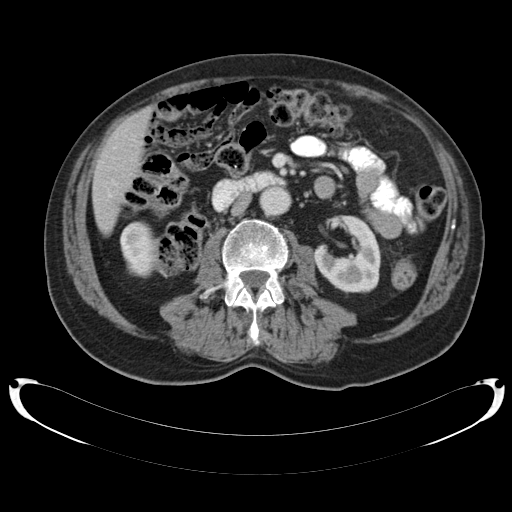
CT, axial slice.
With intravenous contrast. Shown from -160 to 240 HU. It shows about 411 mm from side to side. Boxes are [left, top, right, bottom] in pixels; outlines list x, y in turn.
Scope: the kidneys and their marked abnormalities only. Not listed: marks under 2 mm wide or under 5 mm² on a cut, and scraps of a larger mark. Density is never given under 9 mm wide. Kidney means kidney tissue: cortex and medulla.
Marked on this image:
Right kidney tissue: [118, 220, 155, 278]. Left kidney [312, 214, 383, 294]; the slice crosses its interpolar region.
No lesion is recorded in either kidney on this cut.